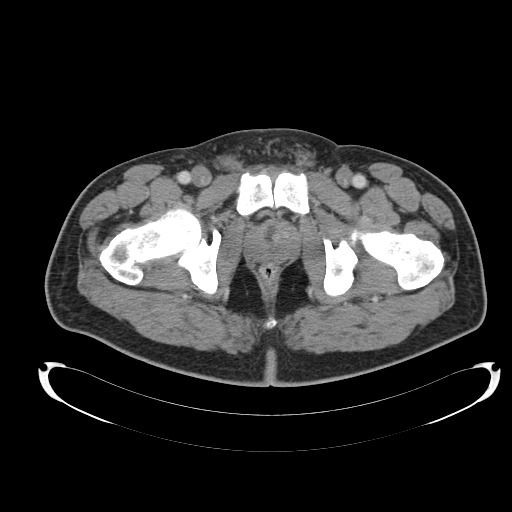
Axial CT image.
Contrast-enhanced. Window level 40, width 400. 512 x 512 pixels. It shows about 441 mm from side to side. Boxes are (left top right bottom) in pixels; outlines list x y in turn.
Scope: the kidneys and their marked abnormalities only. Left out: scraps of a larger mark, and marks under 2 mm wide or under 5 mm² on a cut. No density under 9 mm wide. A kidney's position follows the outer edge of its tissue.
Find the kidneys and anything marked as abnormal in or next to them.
No kidney is on this slice, which lies roughly 18 cm below the level of the kidneys.